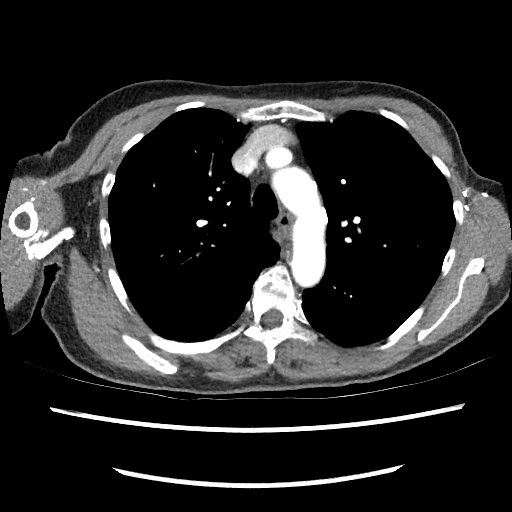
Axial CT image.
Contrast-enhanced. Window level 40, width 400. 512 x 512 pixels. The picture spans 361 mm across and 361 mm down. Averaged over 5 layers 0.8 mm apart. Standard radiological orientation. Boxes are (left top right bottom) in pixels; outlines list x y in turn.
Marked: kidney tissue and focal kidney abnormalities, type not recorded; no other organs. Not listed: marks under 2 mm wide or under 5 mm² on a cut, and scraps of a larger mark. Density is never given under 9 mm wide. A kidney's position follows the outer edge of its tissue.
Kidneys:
The slice lies above the level of the kidneys, by about 15 cm; no kidney tissue is cut.